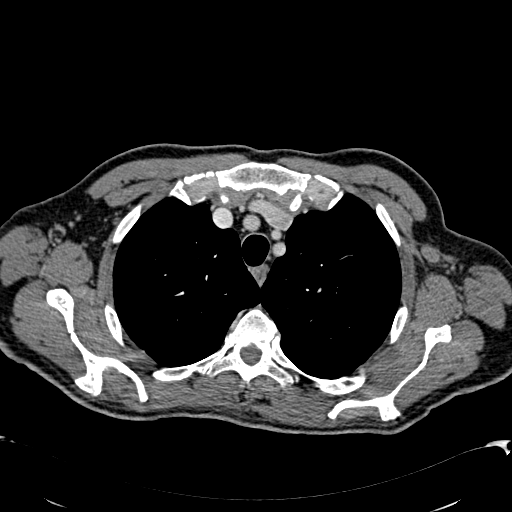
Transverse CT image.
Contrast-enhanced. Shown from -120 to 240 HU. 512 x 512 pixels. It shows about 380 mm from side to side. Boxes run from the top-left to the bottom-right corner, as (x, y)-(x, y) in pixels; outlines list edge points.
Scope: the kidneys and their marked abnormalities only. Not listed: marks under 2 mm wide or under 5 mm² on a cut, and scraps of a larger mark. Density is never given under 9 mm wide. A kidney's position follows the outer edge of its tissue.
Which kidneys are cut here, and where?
No kidney is on this slice, which lies roughly 21 cm above the level of the kidneys.
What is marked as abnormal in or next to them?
None.